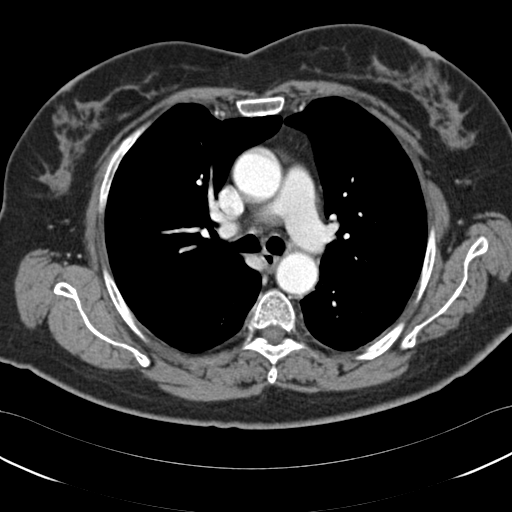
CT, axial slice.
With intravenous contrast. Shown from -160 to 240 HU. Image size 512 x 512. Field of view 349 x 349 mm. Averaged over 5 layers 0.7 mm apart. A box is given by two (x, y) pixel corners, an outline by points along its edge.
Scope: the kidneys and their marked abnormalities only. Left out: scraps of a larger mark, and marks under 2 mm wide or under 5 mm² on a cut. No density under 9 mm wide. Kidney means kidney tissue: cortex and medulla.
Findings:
No kidney is on this slice, which lies roughly 13 cm above the level of the kidneys.